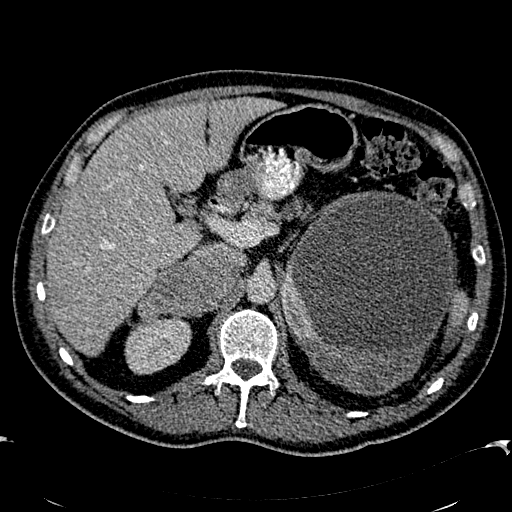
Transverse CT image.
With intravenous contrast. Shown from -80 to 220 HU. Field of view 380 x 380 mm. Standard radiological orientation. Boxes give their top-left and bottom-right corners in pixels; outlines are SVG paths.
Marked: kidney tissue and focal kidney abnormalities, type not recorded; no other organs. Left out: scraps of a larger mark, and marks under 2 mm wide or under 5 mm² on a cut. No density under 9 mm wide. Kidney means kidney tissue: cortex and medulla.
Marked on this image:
The right renal parenchyma is at x1=124 y1=317 x2=193 y2=377, at the level of its upper third. Left kidney tissue: outline M294 257V280L304 308L311 321L313 330L333 350L364 354L400 351L422 343L436 331L427 355L415 368L410 377L401 387L392 393H382V395H362L335 385L326 379L318 371L300 347L297 338L286 318V311L283 303V283Z.
The left kidney has a focal lesion of 125 mm, outline M357 194H391L405 197L427 211L439 223L444 230L449 244L451 246L452 255L454 259V274L449 296L442 316L438 326L431 336L423 343L414 347L401 351L370 354L349 353L332 350L314 333L311 322L302 304L294 281L293 265L297 247L303 233L318 213L325 207L342 198Z; mean about 15 HU, darker than the nearby kidney tissue (about 60 HU).
The right kidney shows no marked focal lesion here.